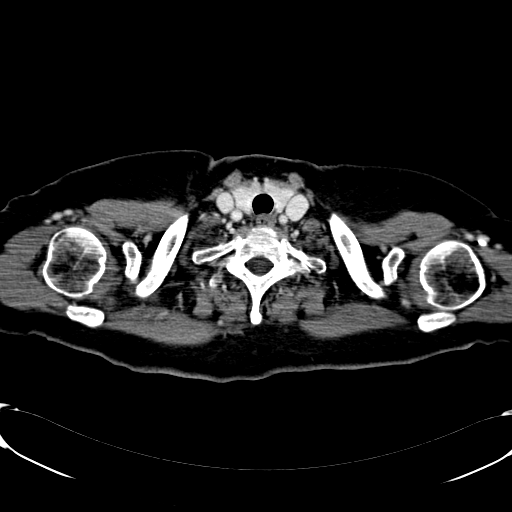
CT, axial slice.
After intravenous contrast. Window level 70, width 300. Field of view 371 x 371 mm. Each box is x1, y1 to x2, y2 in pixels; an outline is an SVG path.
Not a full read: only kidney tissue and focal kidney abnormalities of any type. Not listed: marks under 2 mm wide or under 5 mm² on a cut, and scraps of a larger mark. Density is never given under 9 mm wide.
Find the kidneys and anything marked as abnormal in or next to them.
This slice is roughly 24 cm above the level of the kidneys and shows no kidney.